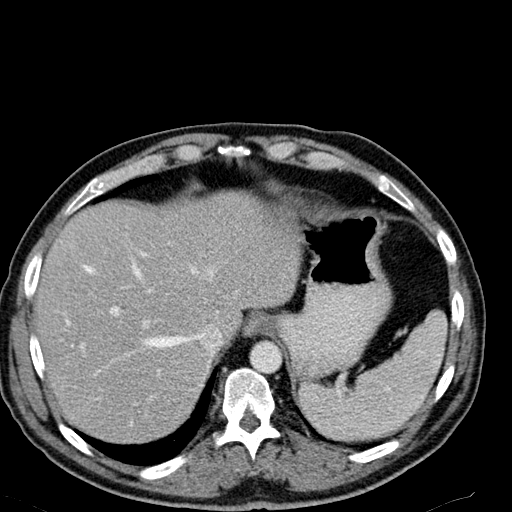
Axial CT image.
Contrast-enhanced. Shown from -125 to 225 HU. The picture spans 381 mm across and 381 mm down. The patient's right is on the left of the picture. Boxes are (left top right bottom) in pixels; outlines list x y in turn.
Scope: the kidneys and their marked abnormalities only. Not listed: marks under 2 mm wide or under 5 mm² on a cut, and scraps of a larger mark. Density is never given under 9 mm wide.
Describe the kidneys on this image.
No kidney is on this slice, which lies roughly 4 cm above the level of the kidneys.